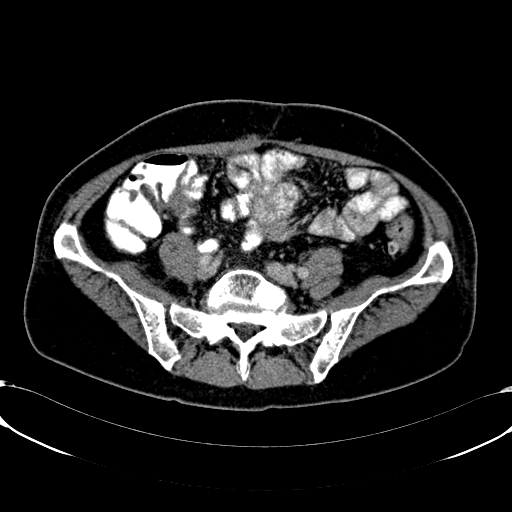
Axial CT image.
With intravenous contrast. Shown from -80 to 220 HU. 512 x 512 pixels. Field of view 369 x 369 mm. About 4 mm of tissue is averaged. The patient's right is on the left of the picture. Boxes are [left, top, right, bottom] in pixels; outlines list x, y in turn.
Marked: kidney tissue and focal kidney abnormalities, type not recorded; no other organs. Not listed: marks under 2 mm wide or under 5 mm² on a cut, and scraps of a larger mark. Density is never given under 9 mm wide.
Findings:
No kidney is on this slice, which lies roughly 6 cm below the level of the kidneys.